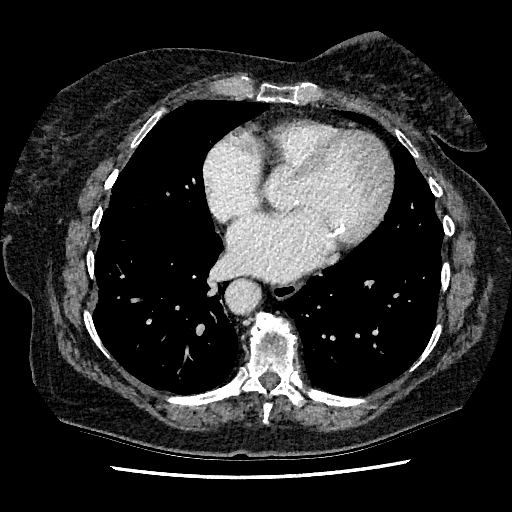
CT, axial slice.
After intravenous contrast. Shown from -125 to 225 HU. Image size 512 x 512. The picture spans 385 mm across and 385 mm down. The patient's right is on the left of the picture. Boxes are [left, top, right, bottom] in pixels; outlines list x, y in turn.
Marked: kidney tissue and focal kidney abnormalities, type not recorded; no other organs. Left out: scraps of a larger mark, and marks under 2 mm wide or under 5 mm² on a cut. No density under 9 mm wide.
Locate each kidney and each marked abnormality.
The slice lies above the level of the kidneys, by about 3 cm; no kidney tissue is cut.